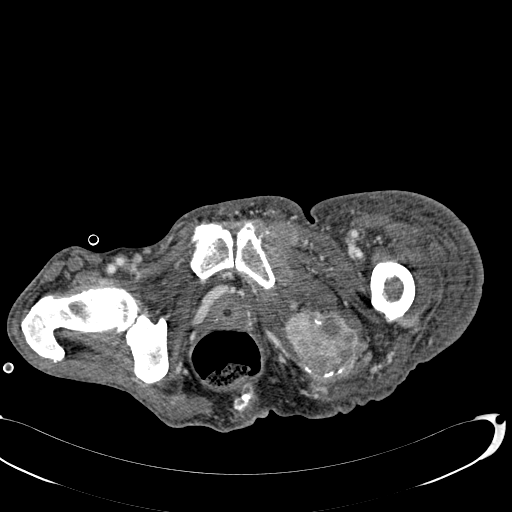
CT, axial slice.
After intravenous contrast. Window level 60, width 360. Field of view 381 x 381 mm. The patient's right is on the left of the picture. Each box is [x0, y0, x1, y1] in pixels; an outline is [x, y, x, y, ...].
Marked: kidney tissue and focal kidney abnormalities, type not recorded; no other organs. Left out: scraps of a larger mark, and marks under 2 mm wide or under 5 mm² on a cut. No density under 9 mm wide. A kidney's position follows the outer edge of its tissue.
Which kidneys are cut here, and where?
This slice is roughly 15 cm below the level of the kidney and shows no kidney.
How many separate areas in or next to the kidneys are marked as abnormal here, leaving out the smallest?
None.